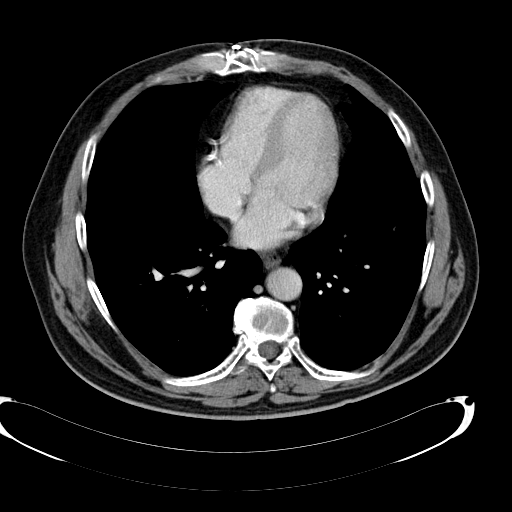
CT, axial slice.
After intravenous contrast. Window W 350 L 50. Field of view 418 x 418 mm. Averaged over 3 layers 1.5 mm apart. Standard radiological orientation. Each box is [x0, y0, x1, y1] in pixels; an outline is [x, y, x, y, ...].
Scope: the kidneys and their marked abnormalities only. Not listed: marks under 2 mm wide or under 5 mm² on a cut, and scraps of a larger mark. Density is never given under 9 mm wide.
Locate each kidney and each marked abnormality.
No kidney is on this slice, which lies about 10 cm above the level of the kidneys.